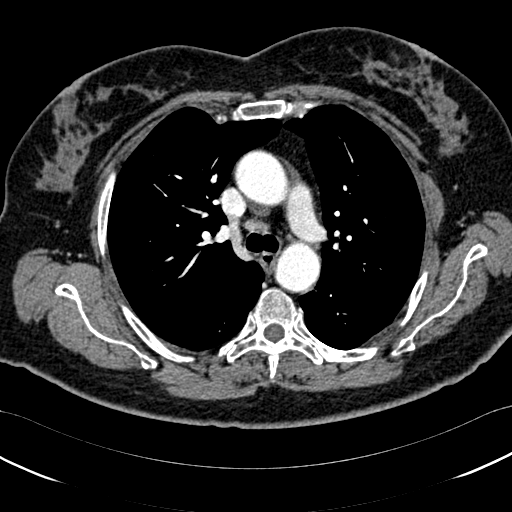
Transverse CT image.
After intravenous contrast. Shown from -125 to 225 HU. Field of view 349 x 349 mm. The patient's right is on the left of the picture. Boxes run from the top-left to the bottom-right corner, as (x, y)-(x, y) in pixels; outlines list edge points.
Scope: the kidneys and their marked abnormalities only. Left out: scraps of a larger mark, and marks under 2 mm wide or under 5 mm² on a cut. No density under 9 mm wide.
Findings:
The slice lies above the level of the kidneys, by roughly 14 cm; no kidney tissue is cut.